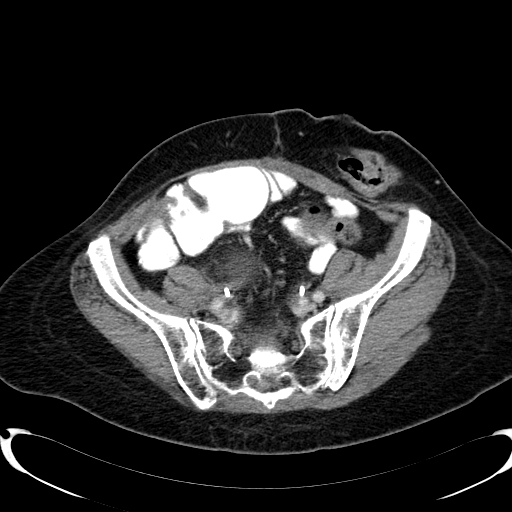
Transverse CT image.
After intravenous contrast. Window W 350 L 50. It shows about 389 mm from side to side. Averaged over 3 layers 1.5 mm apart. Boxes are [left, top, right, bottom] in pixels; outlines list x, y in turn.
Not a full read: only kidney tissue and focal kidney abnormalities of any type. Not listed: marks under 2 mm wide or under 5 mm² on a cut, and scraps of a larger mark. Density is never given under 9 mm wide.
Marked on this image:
The slice lies below the level of the kidneys, by about 9 cm; no kidney tissue is cut.